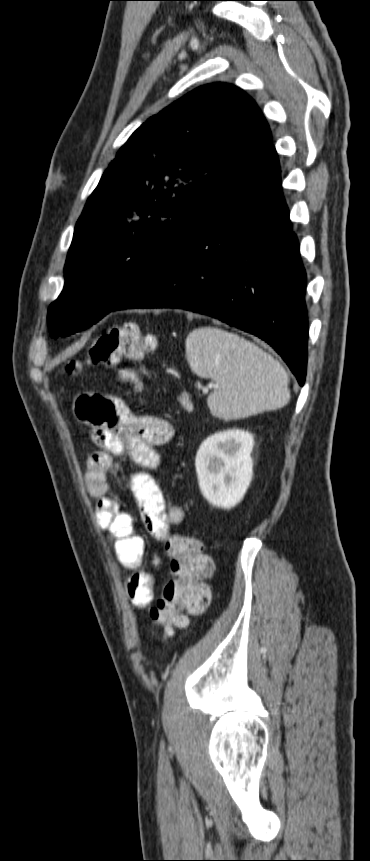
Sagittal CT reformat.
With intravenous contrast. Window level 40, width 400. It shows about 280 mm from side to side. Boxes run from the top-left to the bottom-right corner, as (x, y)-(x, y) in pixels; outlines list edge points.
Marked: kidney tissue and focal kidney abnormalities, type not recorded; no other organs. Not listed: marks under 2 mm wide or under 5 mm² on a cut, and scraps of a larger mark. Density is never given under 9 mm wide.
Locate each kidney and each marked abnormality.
Left kidney tissue: outline (225, 430) (244, 430) (250, 432) (255, 439) (255, 445) (250, 453) (253, 457) (254, 463) (254, 471) (250, 486) (246, 494) (243, 496) (243, 498) (234, 507) (231, 507) (229, 509) (214, 507) (207, 502) (207, 500) (202, 495) (201, 488) (198, 483) (197, 470) (195, 467) (195, 456) (203, 440) (215, 432) (221, 432).
Lesion of the left kidney, posterior part, 0.9 x 0.7 cm, at (249, 444)-(261, 456).